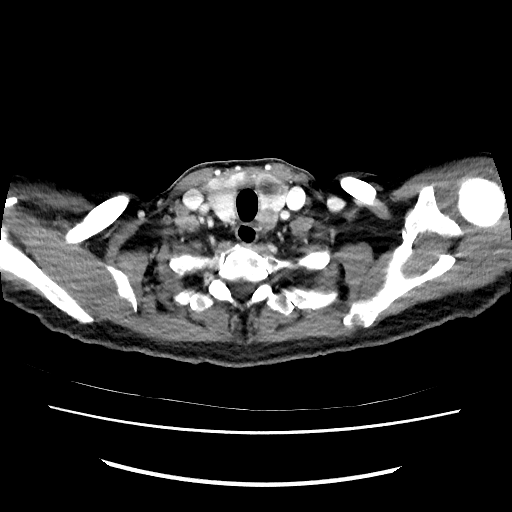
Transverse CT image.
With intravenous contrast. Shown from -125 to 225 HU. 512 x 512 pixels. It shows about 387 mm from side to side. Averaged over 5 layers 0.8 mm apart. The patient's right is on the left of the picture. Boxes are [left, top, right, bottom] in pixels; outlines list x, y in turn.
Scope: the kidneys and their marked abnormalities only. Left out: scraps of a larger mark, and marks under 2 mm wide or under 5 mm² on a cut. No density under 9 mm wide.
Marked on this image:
No kidney is on this slice, which lies roughly 28 cm above the level of the kidney.